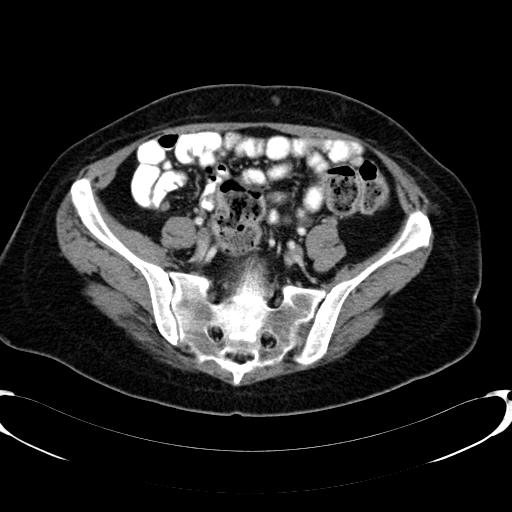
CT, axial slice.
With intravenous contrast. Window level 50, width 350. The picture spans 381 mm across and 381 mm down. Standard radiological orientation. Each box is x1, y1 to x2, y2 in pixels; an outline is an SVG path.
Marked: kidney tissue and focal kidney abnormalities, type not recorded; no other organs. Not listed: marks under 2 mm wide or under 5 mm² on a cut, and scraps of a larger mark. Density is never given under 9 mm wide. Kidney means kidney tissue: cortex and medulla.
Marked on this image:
No kidney is on this slice, which lies roughly 7 cm below the level of the kidneys.